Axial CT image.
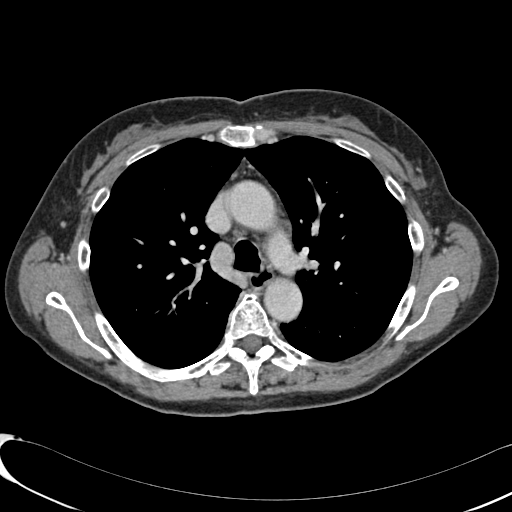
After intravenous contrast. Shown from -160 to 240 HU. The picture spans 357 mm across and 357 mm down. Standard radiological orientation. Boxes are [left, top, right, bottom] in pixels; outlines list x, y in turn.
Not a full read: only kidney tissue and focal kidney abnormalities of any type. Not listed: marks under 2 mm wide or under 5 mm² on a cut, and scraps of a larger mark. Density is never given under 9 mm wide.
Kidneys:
No kidney is on this slice, which lies roughly 18 cm above the level of the kidneys.